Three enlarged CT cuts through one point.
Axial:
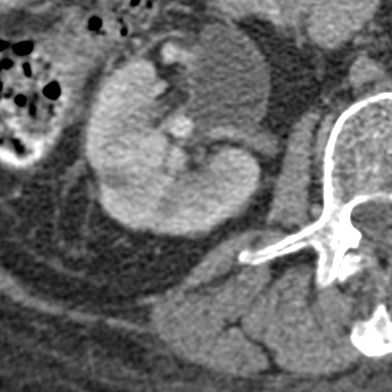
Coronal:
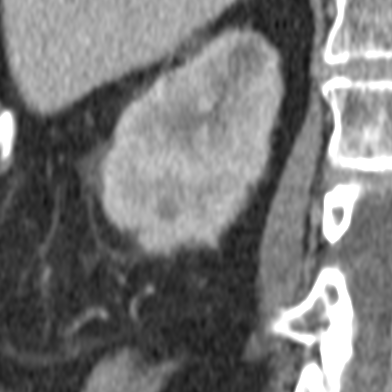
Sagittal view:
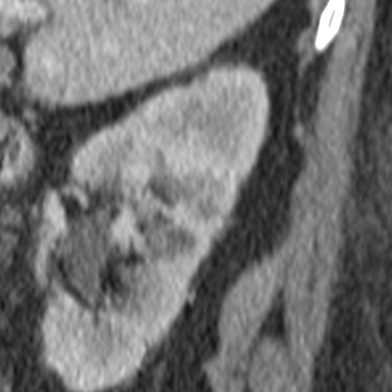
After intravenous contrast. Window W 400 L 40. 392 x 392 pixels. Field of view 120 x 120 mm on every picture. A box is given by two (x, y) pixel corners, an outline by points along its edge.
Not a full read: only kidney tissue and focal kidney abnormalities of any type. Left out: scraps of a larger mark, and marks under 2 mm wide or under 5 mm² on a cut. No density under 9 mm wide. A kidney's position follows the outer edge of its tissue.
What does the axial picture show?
Right kidney tissue: outline (137, 61) (146, 62) (152, 68) (152, 73) (157, 83) (157, 92) (152, 100) (152, 107) (156, 112) (155, 126) (160, 128) (165, 136) (169, 164) (172, 166) (179, 162) (188, 164) (191, 167) (197, 167) (210, 154) (216, 151) (240, 151) (246, 154) (257, 167) (257, 182) (249, 201) (243, 204) (236, 214) (233, 214) (209, 230) (167, 233) (151, 227) (136, 227) (116, 217) (99, 195) (97, 190) (98, 183) (116, 191) (128, 184) (128, 176) (119, 167) (101, 167) (99, 170) (95, 170) (91, 158) (86, 155) (86, 134) (89, 129) (89, 117) (94, 107) (94, 99) (113, 75) (123, 67); the slice crosses its middle third.
The right kidney has a lesion of 10 mm, lateral part, at (95, 165)-(130, 193). The right kidney has a lesion of 6 mm, posterior part, at (155, 196)-(180, 219).
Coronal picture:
Right kidney tissue: outline (225, 28) (257, 29) (262, 37) (269, 39) (279, 59) (280, 103) (271, 129) (266, 163) (235, 217) (214, 241) (202, 245) (188, 244) (169, 251) (151, 248) (140, 243) (135, 236) (128, 232) (105, 202) (101, 187) (106, 173) (104, 167) (108, 161) (109, 146) (120, 124) (123, 112) (145, 92) (153, 80) (168, 69) (177, 67) (186, 58) (196, 57) (216, 34).
Lesion of the right kidney, lateral part, 11 mm, at (80, 148)-(111, 187). Lesion of the right kidney, 7 mm, at (153, 198)-(179, 221). The right kidney has a lesion of 11 mm, upper third, at (175, 35)-(213, 60). 12 mm lesion of the right kidney, upper third, at (226, 41)-(269, 75).
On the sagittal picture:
Right kidney (40, 62)-(274, 391).
Right renal lesion, at (122, 134)-(135, 147); under 5 mm on this cut. The right kidney has a lesion of 6 mm, lower third, at (142, 335)-(167, 352). The right kidney has a lesion of 10 mm, middle third, at (163, 227)-(198, 257). Lesion of the right kidney, at (192, 75)-(209, 89); under 5 mm on this cut. 6 mm lesion of the right kidney, middle third, at (197, 198)-(220, 220).
Axial (155, 196)-(180, 219), coronal (153, 198)-(179, 221) and sagittal (197, 198)-(220, 220) show the same lesion: right kidney, posterior middle third, 7 x 6 x 6 mm (transverse x AP x craniocaudal).